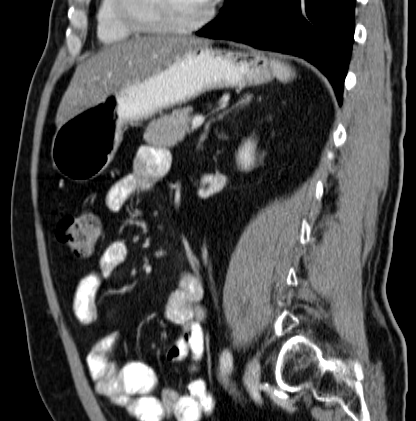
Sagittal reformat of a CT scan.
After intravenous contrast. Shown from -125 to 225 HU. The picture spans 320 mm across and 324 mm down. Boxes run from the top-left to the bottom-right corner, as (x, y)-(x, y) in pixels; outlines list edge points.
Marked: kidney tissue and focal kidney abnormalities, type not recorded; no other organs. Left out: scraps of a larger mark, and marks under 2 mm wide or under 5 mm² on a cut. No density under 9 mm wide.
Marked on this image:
Left kidney tissue: (235, 140)-(257, 172).
No focal abnormality is marked in the left kidney on this image.